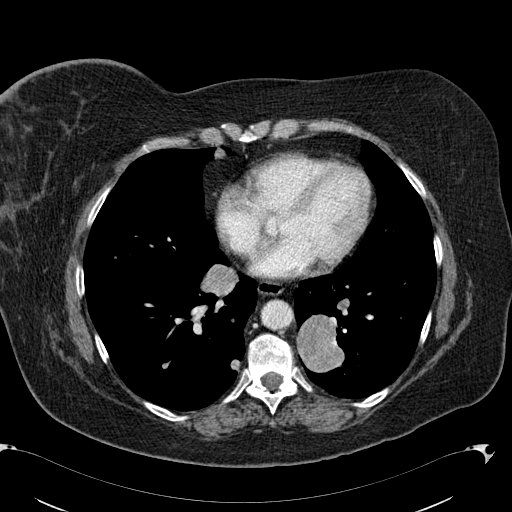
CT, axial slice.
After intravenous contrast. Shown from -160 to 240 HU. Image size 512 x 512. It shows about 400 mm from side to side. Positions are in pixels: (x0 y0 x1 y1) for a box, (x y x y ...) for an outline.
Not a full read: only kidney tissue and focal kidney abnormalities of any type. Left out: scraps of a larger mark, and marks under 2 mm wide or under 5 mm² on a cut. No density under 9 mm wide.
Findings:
No kidney is on this slice, which lies about 7 cm above the level of the kidneys.